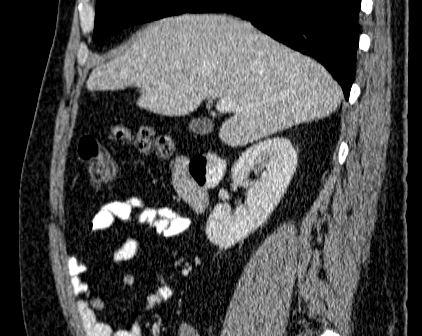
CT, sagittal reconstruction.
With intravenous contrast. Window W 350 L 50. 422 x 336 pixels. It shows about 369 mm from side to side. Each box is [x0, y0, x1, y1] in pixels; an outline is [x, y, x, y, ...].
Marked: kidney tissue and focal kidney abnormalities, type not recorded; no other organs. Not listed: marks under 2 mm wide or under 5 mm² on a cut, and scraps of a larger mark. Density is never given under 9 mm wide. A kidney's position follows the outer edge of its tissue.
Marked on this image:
Right kidney [204, 133, 298, 251].
No focal abnormality is marked in the right kidney on this image.